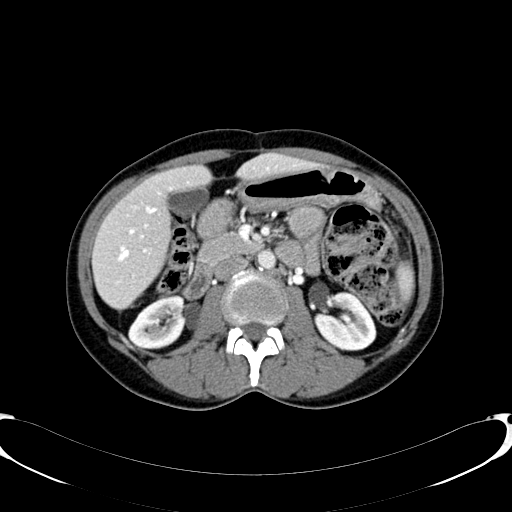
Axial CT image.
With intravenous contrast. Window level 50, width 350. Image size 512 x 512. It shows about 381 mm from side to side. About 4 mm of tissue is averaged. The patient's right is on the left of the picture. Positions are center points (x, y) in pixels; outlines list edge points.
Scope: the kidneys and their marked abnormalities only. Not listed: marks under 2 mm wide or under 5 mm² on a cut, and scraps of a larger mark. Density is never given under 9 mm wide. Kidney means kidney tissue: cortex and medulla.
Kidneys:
Right kidney tissue: outline (167, 297) (180, 297) (183, 300) (184, 325) (179, 337) (172, 344) (166, 345) (165, 347) (161, 348) (136, 347) (129, 339) (129, 329) (131, 325) (136, 320) (138, 314) (142, 310) (147, 308) (153, 302) (158, 301) (161, 298). Left kidney tissue: outline (337, 293) (353, 294) (354, 296) (359, 298) (361, 303) (370, 313) (372, 320) (375, 324) (376, 338) (367, 348) (360, 349) (359, 351) (348, 351) (347, 349) (337, 348) (329, 343) (327, 340) (325, 340) (318, 331) (316, 321) (314, 320) (317, 314) (332, 316) (337, 320) (341, 321) (342, 323) (347, 323) (350, 321) (351, 315) (348, 311) (335, 303) (334, 296), at the level of its interpolar region.
No focal abnormality is marked in either kidney on this image.